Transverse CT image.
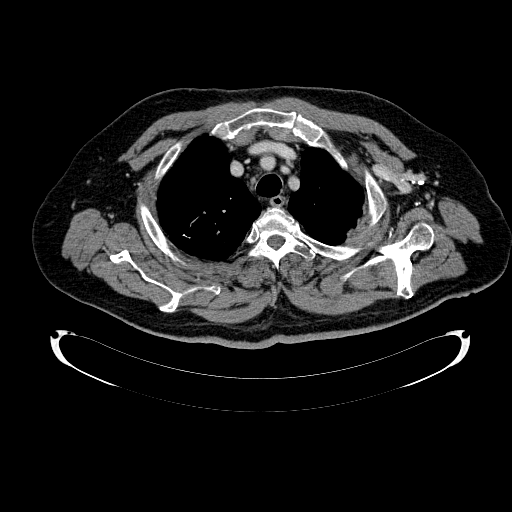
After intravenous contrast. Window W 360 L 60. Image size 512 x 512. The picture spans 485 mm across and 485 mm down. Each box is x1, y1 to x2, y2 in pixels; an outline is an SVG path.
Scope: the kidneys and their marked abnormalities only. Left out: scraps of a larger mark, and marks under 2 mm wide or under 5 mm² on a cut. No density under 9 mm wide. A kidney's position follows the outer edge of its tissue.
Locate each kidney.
No kidney is on this slice, which lies about 23 cm above the level of the kidneys.
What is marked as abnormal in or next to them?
None.